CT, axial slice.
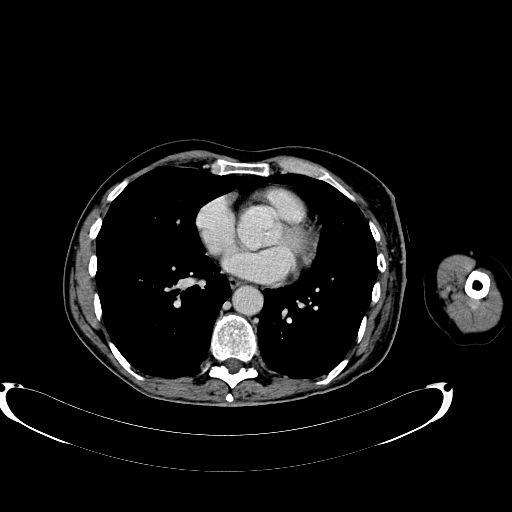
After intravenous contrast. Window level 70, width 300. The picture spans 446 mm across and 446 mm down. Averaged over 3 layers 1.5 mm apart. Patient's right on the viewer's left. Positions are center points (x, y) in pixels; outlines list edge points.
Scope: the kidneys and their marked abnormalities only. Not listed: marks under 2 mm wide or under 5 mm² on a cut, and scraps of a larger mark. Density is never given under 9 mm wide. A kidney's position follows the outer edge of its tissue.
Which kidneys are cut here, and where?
No kidney is on this slice, which lies about 11 cm above the level of the kidneys.
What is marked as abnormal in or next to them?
None.